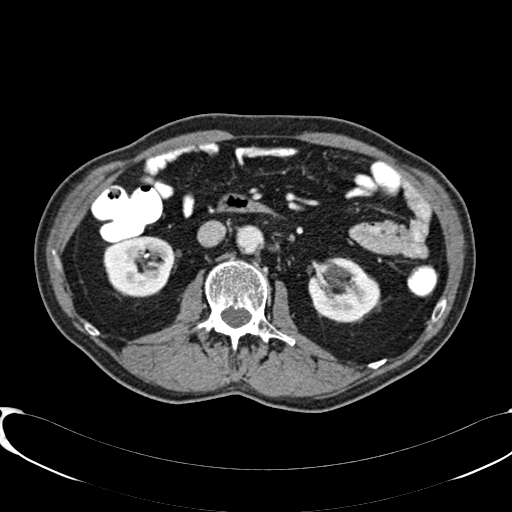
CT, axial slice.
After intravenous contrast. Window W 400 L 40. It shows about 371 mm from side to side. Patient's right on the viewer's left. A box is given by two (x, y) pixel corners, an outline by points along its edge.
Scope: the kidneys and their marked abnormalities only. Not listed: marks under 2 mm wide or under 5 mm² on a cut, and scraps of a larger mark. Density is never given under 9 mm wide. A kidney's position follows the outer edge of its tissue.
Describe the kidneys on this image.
Right kidney tissue: outline (141, 237) (155, 237) (159, 238) (163, 242) (166, 242) (173, 250) (174, 264) (171, 267) (166, 284) (159, 293) (149, 295) (148, 297) (132, 297) (131, 295) (121, 293) (110, 282) (108, 270) (106, 269) (105, 265) (105, 255) (109, 247) (115, 246) (116, 244) (120, 243) (117, 242) (122, 242) (124, 240). Left kidney tissue: outline (334, 258) (345, 258) (355, 262) (372, 279) (374, 279) (377, 282) (378, 286) (380, 287) (381, 294) (380, 302) (378, 303) (378, 305) (367, 313) (362, 319) (357, 320) (356, 322) (338, 322) (337, 320) (330, 319) (329, 317) (320, 315) (316, 311) (315, 306) (313, 305) (311, 294) (309, 293) (309, 283) (311, 282) (313, 277) (325, 292) (330, 295) (350, 294) (355, 290) (355, 285) (351, 280) (351, 275) (330, 262) (330, 259).
No focal abnormality is marked in either kidney on this image.